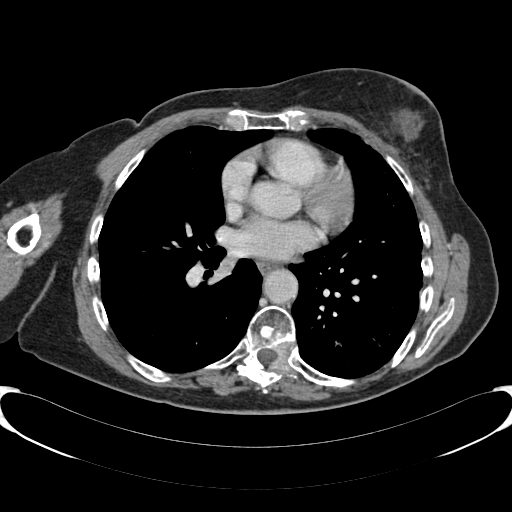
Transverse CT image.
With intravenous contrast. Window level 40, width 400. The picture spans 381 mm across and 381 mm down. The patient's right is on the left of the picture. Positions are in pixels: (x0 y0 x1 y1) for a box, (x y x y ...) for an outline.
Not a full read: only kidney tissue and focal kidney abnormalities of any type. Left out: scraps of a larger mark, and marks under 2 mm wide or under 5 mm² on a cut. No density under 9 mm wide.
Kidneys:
This slice is about 7 cm above the level of the kidneys and shows no kidney.